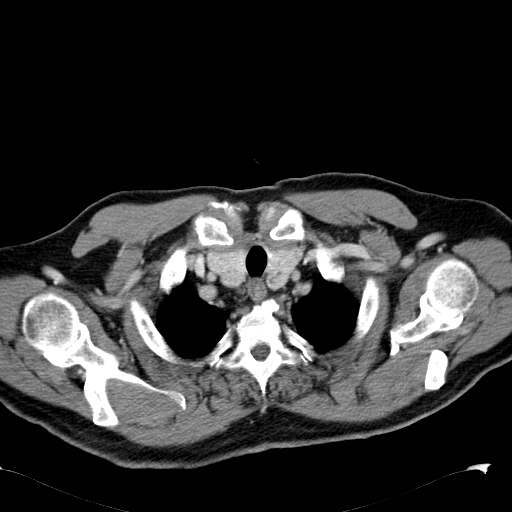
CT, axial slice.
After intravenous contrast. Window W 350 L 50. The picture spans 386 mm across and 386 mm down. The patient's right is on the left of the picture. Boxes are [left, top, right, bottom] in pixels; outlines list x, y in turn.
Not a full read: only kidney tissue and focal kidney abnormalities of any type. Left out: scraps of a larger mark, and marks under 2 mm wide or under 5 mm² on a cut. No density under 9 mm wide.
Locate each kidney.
No kidney is on this slice, which lies about 30 cm above the level of the kidney.
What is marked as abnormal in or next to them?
None.